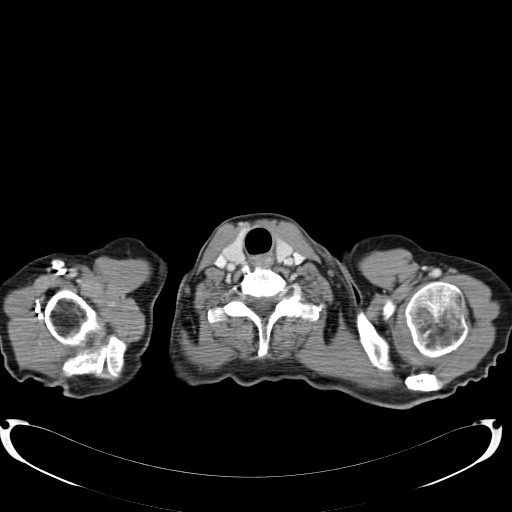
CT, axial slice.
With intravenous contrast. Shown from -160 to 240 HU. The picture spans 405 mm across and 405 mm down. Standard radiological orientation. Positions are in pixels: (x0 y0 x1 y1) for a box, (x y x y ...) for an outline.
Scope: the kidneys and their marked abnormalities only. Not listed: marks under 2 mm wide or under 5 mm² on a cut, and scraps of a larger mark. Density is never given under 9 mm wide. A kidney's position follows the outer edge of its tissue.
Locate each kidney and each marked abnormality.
The slice lies above the level of the kidney, by about 31 cm; no kidney tissue is cut.